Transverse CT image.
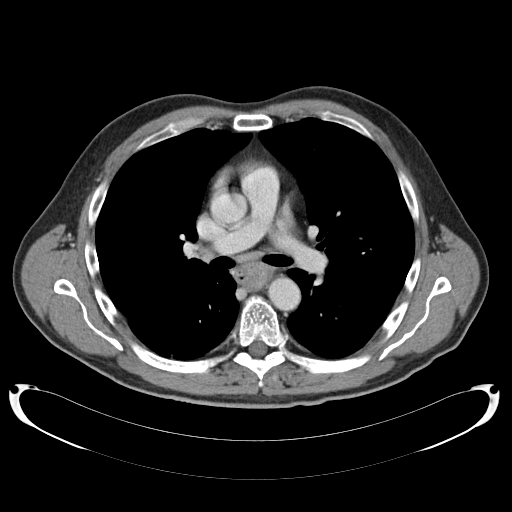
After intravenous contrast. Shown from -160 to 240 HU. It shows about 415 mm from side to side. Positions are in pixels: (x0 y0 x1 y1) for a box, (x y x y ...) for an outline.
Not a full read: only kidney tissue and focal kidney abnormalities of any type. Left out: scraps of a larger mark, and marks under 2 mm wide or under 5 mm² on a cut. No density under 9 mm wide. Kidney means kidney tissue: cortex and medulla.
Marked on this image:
No kidney is on this slice, which lies about 15 cm above the level of the kidneys.